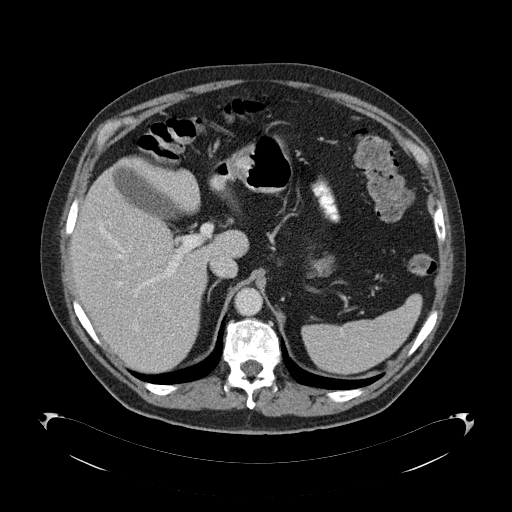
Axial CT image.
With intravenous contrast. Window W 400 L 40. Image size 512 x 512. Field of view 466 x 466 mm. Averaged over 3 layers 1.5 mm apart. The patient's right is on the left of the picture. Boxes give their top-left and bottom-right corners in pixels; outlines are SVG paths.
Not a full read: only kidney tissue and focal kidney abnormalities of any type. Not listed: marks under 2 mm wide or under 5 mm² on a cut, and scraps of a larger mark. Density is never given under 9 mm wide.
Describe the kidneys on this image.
This slice is roughly 4 cm above the level of the kidneys and shows no kidney.